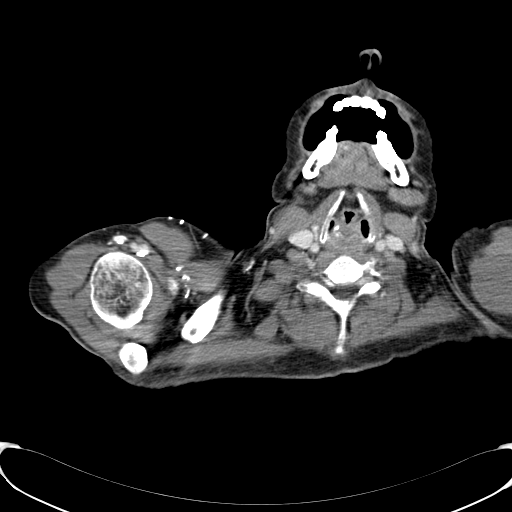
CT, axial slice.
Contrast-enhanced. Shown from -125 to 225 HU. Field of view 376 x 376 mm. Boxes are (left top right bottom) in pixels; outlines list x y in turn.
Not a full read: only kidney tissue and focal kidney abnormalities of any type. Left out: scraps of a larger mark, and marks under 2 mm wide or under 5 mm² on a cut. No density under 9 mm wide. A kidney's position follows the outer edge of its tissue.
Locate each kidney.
No kidney is on this slice, which lies about 28 cm above the level of the kidneys.
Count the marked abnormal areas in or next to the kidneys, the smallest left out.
None.